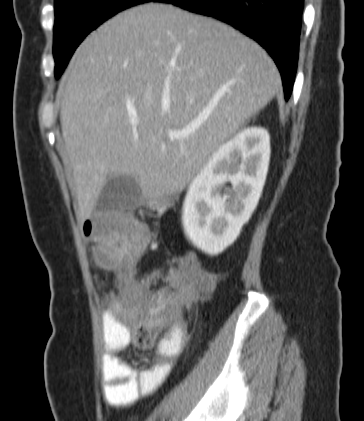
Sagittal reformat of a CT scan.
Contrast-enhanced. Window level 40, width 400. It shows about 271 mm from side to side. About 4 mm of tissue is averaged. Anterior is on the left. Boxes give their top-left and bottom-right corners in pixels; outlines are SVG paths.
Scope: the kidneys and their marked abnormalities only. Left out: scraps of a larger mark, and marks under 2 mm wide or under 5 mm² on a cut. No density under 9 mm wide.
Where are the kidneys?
Right kidney tissue: outline M249 127H259L265 129L268 132L270 138V161L264 179V188L261 191L259 203L253 211L249 220L242 228L236 240L225 250L218 254H208L198 248L189 239L185 232L183 226V206L186 195L188 193L189 187L193 179L200 172V170L206 164L213 153L221 145L226 141L230 140L237 133Z.
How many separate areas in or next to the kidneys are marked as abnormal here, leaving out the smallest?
None.
No focal abnormality is marked in the right kidney on this image.